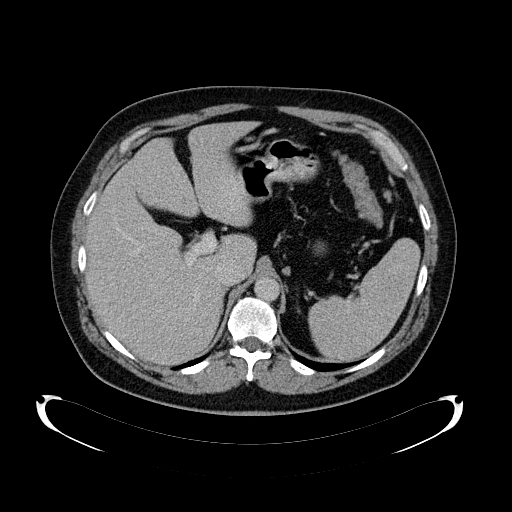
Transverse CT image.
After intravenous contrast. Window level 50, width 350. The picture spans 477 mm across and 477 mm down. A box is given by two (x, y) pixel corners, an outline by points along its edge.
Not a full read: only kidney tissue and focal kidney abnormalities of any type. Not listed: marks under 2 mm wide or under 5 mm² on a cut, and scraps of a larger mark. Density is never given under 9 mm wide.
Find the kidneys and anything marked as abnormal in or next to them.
This slice is less than 3 cm above the level of the kidneys and shows no kidney.